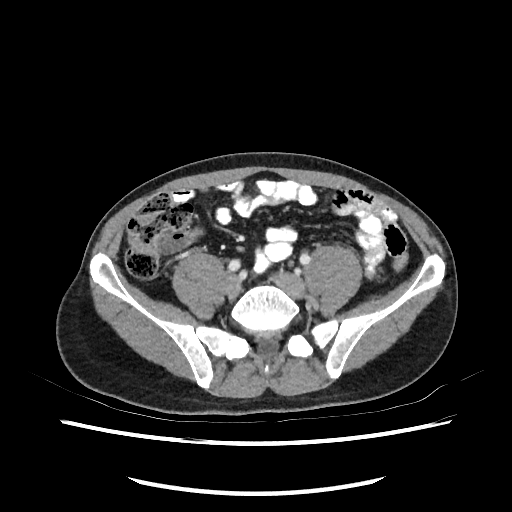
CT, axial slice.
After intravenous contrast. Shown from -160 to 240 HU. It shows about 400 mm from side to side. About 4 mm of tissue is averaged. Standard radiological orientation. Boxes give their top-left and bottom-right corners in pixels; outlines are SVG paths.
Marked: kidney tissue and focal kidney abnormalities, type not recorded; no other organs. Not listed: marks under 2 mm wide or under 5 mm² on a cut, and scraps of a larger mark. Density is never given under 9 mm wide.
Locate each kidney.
This slice is roughly 7 cm below the level of the kidneys and shows no kidney.
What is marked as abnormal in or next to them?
None.